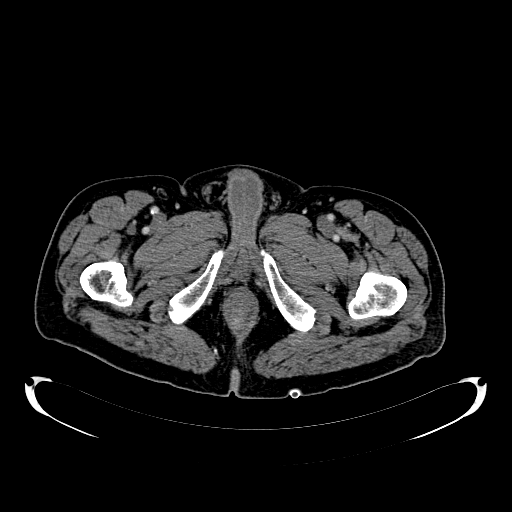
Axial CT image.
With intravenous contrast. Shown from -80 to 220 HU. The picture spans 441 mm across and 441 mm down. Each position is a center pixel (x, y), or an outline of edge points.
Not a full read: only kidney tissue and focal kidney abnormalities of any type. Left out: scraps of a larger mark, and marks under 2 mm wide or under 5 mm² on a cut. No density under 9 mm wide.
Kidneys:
No kidney is on this slice, which lies about 18 cm below the level of the kidneys.